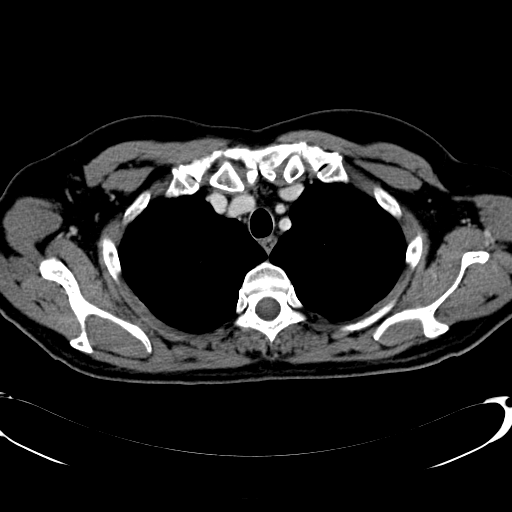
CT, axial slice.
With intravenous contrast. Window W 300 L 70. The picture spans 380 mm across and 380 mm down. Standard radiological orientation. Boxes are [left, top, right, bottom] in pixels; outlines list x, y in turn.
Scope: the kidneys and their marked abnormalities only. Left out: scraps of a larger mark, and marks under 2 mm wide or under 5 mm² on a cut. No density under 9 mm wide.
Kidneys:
This slice is roughly 21 cm above the level of the kidneys and shows no kidney.